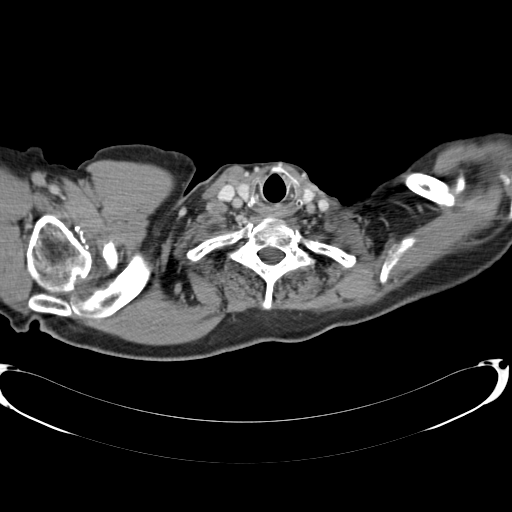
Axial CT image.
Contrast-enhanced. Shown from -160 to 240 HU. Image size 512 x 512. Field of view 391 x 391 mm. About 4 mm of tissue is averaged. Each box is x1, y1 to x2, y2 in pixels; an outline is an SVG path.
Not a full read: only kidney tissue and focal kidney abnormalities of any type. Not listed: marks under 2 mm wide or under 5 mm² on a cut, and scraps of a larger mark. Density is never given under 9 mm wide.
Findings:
This slice is about 31 cm above the level of the kidneys and shows no kidney.